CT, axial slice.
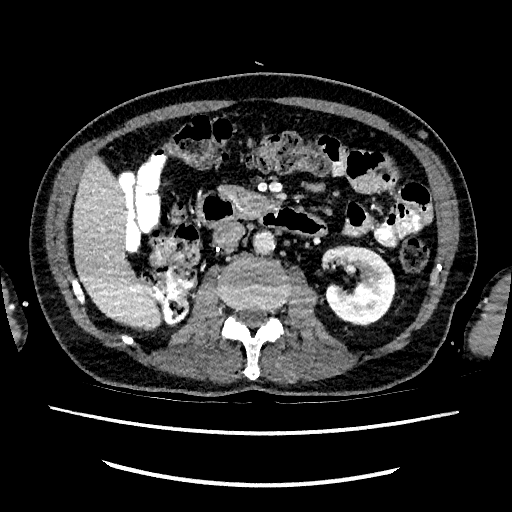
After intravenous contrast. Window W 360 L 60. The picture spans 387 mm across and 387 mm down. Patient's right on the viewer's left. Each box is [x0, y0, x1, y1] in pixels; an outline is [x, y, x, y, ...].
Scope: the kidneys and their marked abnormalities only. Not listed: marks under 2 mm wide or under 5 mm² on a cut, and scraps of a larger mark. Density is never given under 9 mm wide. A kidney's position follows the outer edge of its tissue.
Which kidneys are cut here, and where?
There is no right kidney. Left kidney tissue: outline [341, 246, 364, 247, 365, 249, 372, 250, 374, 253, 380, 255, 384, 259, 386, 264, 392, 271, 394, 279, 394, 294, 392, 302, 390, 303, 388, 310, 385, 312, 385, 314, 380, 319, 373, 321, 372, 323, 352, 323, 351, 321, 340, 318, 329, 306, 327, 300, 327, 287, 329, 284, 335, 284, 341, 290, 348, 292, 349, 294, 351, 294, 355, 289, 357, 283, 361, 279, 360, 271, 355, 266, 349, 264, 334, 262, 328, 266, 328, 269, 323, 269, 321, 258, 323, 257, 325, 251, 332, 249, 333, 247].
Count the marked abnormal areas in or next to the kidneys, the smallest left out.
None.
The left kidney shows no marked focal lesion here.